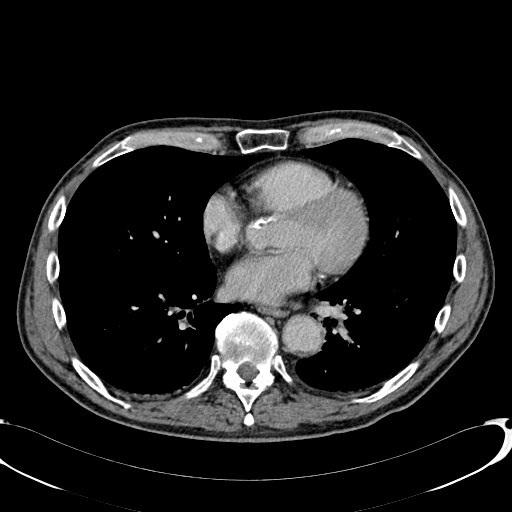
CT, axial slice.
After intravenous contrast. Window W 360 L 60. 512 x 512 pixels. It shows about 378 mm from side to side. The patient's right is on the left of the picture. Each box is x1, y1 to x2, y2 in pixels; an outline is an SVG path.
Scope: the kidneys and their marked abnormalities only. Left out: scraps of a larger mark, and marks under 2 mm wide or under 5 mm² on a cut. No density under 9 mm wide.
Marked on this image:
The slice lies above the level of the kidneys, by roughly 12 cm; no kidney tissue is cut.